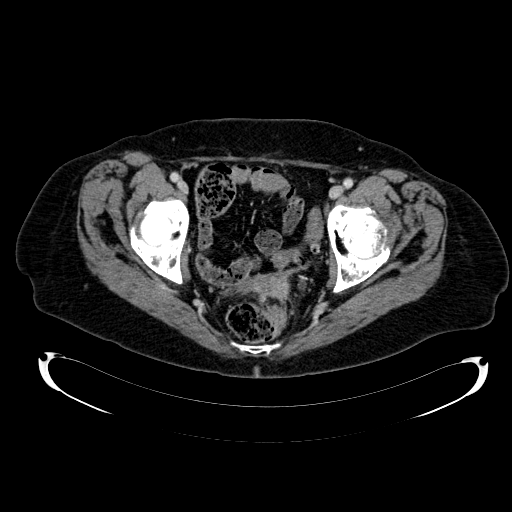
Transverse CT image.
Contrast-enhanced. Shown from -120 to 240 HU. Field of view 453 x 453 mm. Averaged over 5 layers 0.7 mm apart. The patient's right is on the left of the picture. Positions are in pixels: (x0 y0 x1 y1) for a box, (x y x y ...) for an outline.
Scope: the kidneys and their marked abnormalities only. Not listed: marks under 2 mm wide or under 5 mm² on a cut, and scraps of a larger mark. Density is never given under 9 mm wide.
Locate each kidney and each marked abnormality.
No kidney is on this slice, which lies roughly 14 cm below the level of the kidneys.